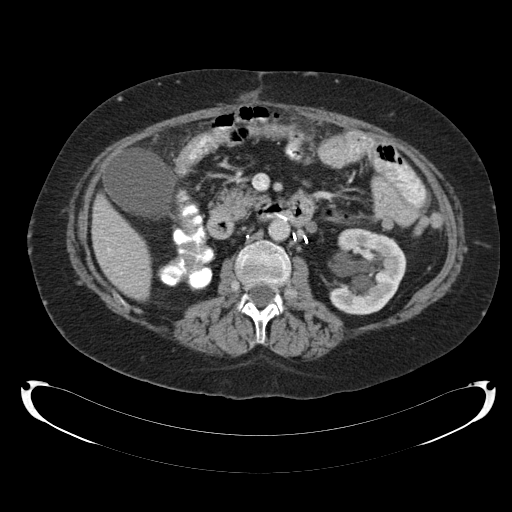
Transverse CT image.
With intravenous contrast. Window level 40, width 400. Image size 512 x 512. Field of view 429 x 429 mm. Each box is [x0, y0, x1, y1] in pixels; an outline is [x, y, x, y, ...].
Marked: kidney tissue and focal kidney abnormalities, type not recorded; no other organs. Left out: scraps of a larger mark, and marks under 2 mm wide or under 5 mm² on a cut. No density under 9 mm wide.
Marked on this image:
The right renal fossa holds no kidney. Left kidney tissue: outline [347, 229, 364, 229, 372, 233, 387, 236, 388, 238, 394, 240, 405, 254, 406, 271, 403, 275, 399, 286, 397, 287, 394, 296, 383, 308, 375, 311, 374, 313, 346, 313, 345, 311, 335, 307, 332, 302, 331, 292, 334, 289, 342, 288, 343, 286, 347, 286, 357, 296, 362, 296, 365, 294, 376, 285, 377, 273, 382, 270, 384, 266, 383, 260, 380, 254, 374, 251, 373, 249, 357, 247, 346, 252, 341, 251, 338, 245, 338, 239, 340, 234]; the slice crosses its middle third.
Area marked in the left renal sinus, outline [334, 255, 341, 256, 344, 259, 346, 258, 353, 258, 360, 260, 364, 259, 367, 263, 375, 263, 374, 270, 366, 275, 369, 279, 367, 289, 356, 293, 353, 291, 353, 285, 355, 283, 348, 273, 344, 277, 335, 274, 332, 269]; lesion or part of the collecting system, not told apart; about 5 HU inside, darker than the nearby kidney tissue (about 95 HU).